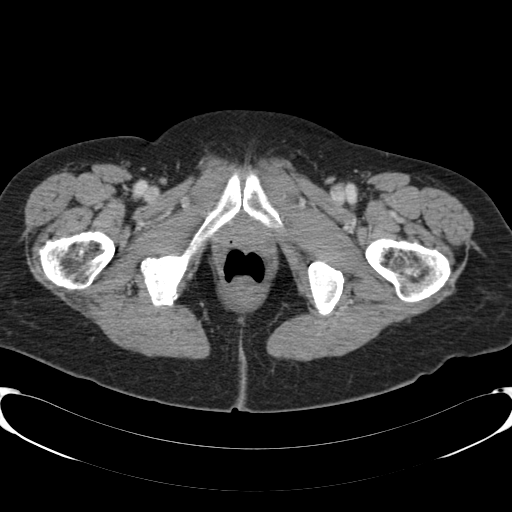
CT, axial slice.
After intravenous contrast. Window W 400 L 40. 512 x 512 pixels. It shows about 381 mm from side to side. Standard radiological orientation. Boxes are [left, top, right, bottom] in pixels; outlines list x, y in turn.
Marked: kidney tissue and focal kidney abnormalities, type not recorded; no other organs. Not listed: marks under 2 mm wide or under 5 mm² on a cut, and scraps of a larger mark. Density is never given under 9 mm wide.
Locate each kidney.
The slice lies below the level of the kidneys, by roughly 17 cm; no kidney tissue is cut.
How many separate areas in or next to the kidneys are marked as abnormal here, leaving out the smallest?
None.